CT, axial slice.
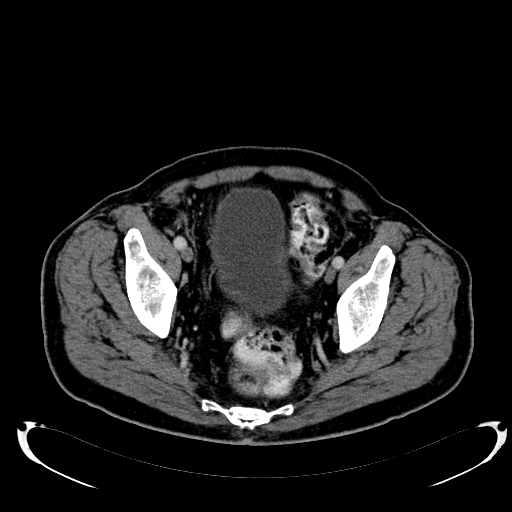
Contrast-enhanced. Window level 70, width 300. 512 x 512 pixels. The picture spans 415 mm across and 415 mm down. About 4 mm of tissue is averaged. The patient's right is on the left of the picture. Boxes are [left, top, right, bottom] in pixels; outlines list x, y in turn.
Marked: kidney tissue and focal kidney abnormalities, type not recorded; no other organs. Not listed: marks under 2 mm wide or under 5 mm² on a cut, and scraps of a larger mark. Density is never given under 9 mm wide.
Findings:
The slice lies below the level of the kidneys, by roughly 12 cm; no kidney tissue is cut.